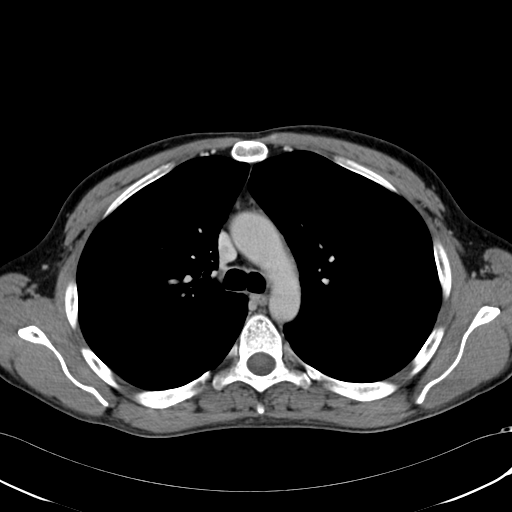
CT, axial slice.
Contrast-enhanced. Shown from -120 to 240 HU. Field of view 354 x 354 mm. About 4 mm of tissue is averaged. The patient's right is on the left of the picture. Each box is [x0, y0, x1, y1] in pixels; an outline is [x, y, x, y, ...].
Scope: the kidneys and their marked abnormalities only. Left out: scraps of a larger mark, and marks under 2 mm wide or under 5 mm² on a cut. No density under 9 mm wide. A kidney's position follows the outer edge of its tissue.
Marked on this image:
The slice lies above the level of the kidneys, by roughly 21 cm; no kidney tissue is cut.